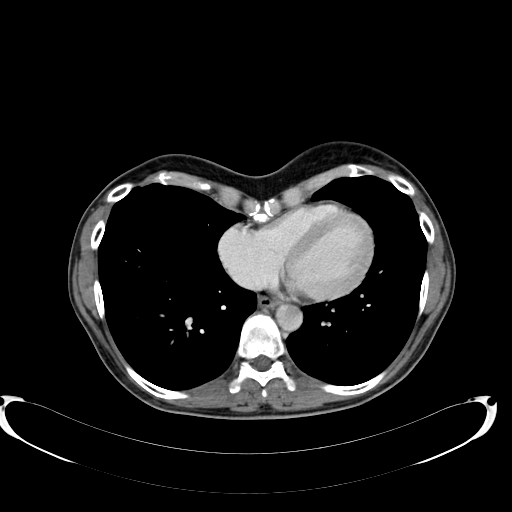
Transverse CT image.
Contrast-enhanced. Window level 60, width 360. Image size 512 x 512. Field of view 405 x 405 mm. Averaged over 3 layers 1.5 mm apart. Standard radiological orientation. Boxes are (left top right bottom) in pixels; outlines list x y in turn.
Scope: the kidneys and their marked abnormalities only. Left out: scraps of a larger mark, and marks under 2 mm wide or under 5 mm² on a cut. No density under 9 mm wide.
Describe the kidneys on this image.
No kidney is on this slice, which lies roughly 8 cm above the level of the kidney.